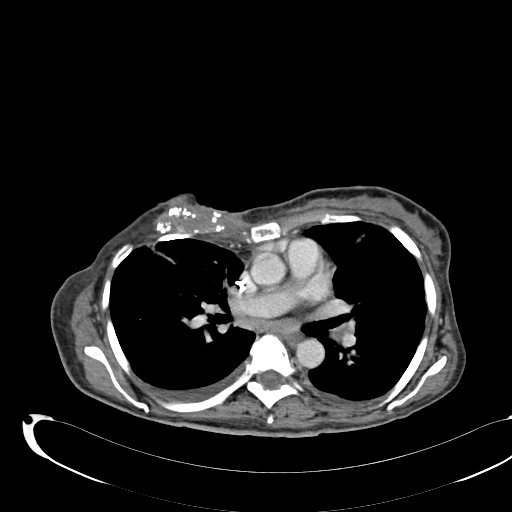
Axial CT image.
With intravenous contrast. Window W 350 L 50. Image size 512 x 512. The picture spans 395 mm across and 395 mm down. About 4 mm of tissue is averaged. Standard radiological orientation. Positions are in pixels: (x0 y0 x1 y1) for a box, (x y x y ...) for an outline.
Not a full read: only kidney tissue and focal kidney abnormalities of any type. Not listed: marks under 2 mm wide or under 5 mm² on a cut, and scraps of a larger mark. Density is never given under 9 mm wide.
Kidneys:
No kidney is on this slice, which lies roughly 11 cm above the level of the kidneys.